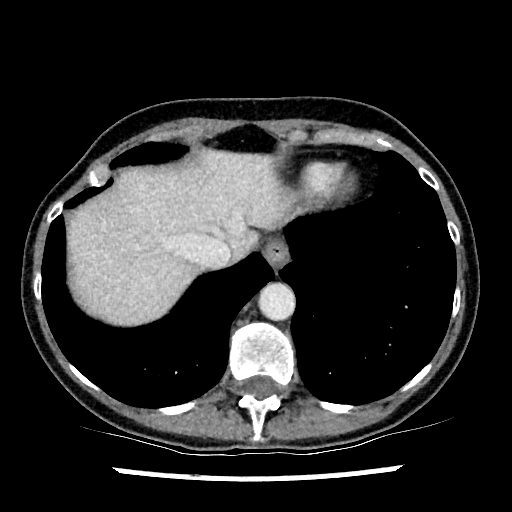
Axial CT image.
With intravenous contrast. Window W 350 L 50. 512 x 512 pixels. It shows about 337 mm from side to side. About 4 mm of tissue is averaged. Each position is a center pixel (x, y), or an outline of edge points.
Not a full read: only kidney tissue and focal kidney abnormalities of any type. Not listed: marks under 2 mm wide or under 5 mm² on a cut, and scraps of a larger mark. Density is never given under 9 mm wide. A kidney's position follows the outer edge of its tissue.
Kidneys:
This slice is less than 3 cm above the level of the kidneys and shows no kidney.